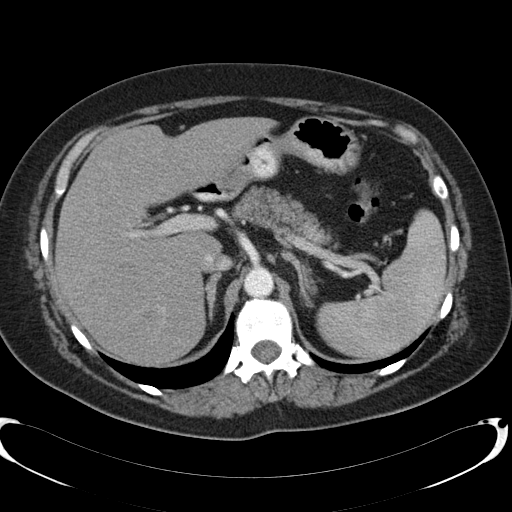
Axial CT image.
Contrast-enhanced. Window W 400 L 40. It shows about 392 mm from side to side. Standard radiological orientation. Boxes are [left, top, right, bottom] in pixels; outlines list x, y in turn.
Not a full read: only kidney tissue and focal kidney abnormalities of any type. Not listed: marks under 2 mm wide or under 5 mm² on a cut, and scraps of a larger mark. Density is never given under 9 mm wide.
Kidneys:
No kidney is on this slice, which lies less than 3 cm above the level of the kidneys.